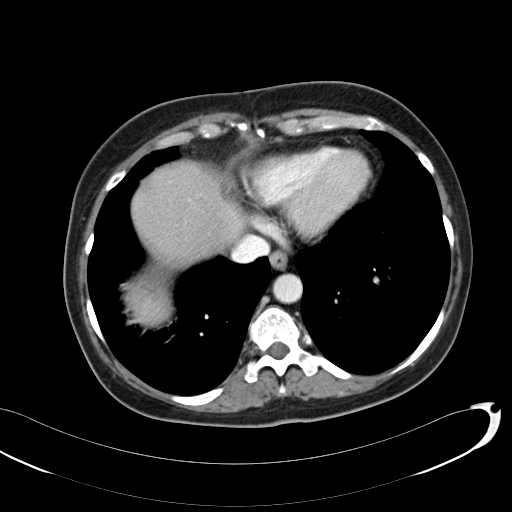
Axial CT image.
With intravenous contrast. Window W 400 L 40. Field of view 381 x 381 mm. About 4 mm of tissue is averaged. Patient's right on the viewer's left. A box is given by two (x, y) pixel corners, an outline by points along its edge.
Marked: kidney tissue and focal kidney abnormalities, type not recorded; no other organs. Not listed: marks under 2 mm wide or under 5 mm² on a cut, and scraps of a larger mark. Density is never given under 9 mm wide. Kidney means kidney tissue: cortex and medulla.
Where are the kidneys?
No kidney is on this slice, which lies roughly 8 cm above the level of the kidneys.
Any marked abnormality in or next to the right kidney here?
No.
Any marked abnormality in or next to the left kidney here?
No.